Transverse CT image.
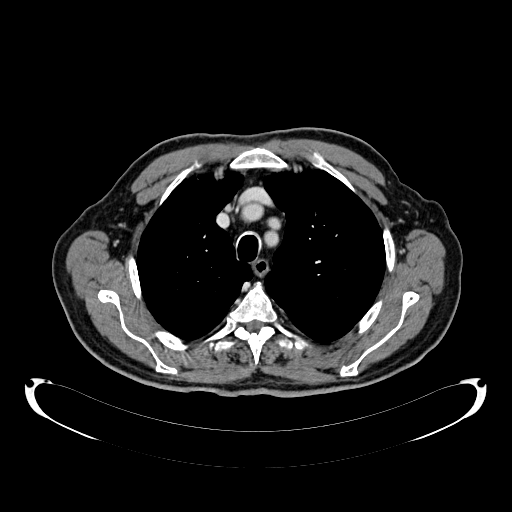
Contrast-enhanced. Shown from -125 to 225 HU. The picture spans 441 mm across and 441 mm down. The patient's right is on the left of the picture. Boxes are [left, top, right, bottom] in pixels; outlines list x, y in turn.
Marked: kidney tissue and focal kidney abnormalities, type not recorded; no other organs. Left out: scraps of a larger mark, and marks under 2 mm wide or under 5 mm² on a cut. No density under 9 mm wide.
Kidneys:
No kidney is on this slice, which lies about 21 cm above the level of the kidneys.